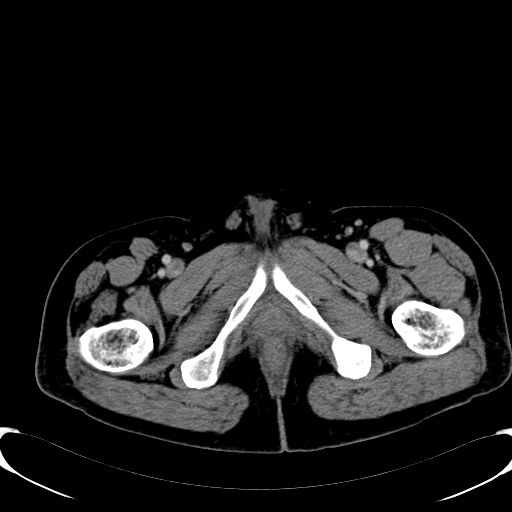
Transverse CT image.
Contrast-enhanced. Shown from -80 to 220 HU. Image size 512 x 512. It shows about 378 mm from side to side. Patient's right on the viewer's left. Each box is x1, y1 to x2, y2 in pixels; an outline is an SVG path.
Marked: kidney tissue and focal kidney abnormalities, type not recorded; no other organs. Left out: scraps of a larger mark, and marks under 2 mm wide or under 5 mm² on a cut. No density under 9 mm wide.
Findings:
The slice lies below the level of the kidney, by about 19 cm; no kidney tissue is cut.